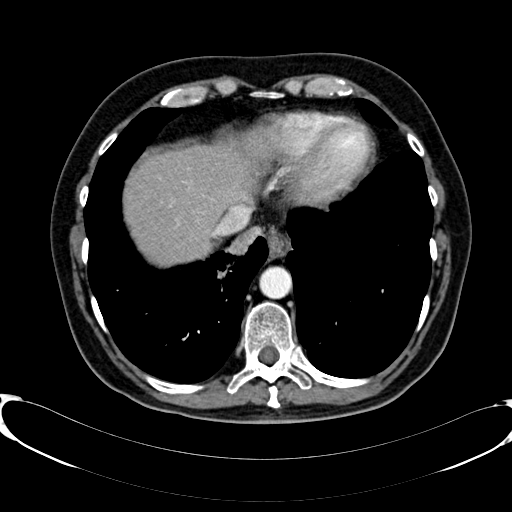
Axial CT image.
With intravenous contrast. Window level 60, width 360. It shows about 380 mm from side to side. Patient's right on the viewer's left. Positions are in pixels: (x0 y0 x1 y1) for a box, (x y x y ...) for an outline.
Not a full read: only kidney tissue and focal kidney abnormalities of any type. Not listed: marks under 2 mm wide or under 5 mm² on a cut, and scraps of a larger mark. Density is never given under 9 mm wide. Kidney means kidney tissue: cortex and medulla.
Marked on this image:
No kidney is on this slice, which lies roughly 8 cm above the level of the kidneys.